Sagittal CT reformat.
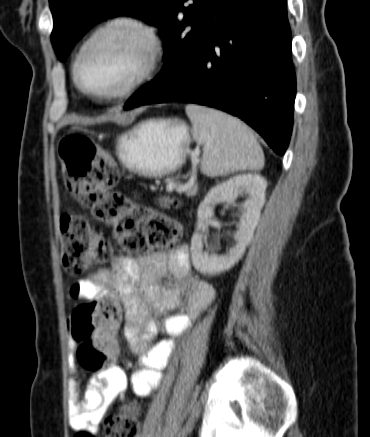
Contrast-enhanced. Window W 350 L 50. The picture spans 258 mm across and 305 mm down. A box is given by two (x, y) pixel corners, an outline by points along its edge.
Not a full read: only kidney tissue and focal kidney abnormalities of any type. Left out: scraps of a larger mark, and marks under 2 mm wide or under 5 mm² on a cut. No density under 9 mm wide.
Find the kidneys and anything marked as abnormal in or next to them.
The left renal parenchyma is at (188, 171)-(269, 276).
The left kidney shows no marked lesion here.